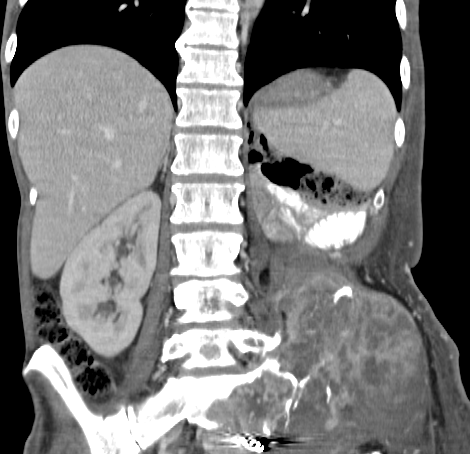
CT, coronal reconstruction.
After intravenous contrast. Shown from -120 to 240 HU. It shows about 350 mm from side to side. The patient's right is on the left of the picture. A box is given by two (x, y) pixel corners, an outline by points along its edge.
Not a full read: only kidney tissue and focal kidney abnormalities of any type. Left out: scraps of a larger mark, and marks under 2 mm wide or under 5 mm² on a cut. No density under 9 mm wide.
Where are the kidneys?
Right kidney tissue: (59, 189)-(163, 358). The left renal fossa holds no kidney.
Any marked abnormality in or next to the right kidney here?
No. The right kidney shows no marked lesion here.
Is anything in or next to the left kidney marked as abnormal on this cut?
No.